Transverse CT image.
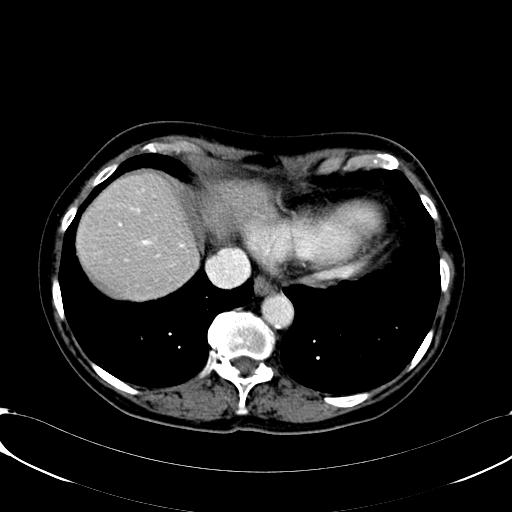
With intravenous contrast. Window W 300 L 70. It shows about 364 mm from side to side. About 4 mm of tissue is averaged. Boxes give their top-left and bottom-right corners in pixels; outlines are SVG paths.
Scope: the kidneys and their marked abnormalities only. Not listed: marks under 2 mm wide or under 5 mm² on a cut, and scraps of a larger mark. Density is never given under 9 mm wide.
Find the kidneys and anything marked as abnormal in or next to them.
This slice is roughly 7 cm above the level of the kidneys and shows no kidney.